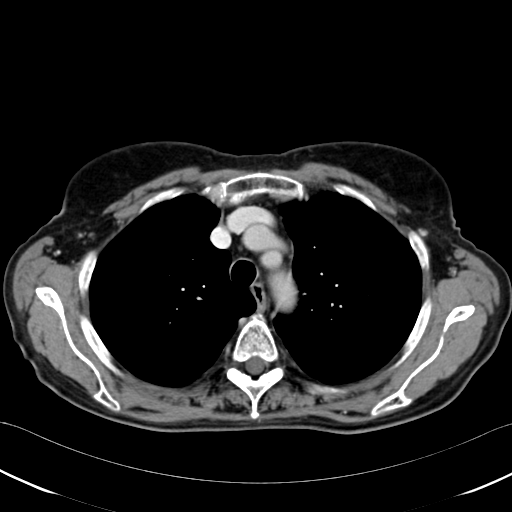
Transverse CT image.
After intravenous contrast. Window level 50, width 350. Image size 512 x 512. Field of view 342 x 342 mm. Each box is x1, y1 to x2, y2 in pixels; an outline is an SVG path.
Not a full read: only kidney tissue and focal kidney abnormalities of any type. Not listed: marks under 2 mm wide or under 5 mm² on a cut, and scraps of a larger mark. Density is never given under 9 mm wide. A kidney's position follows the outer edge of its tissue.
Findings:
No kidney is on this slice, which lies about 20 cm above the level of the kidneys.